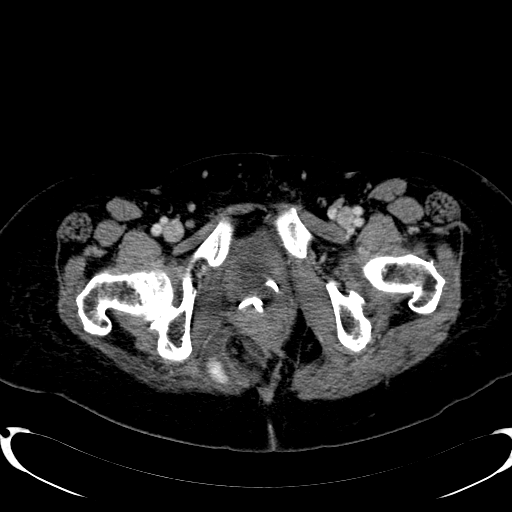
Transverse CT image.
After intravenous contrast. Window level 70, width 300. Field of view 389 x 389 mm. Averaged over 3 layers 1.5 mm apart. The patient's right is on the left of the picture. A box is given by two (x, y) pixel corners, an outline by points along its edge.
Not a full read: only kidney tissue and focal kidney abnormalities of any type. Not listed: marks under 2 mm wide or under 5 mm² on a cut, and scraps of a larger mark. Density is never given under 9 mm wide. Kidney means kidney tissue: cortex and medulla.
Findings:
The slice lies below the level of the kidneys, by about 20 cm; no kidney tissue is cut.